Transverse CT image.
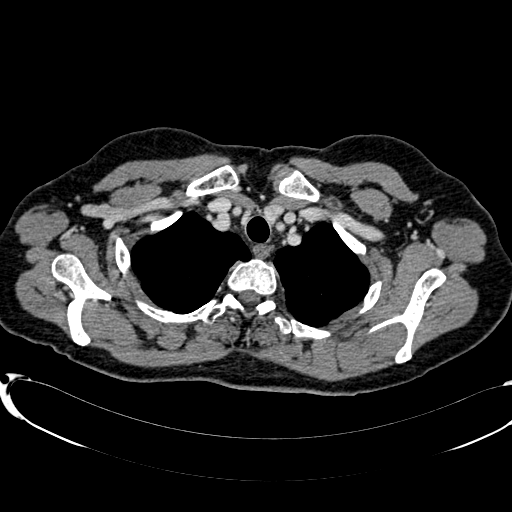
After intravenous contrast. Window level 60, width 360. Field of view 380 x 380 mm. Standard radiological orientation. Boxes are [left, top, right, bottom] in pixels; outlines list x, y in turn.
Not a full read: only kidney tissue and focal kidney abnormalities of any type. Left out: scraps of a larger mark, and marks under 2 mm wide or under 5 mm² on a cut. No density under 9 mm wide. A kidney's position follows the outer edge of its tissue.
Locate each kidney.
No kidney is on this slice, which lies roughly 27 cm above the level of the kidneys.
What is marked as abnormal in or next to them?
None.